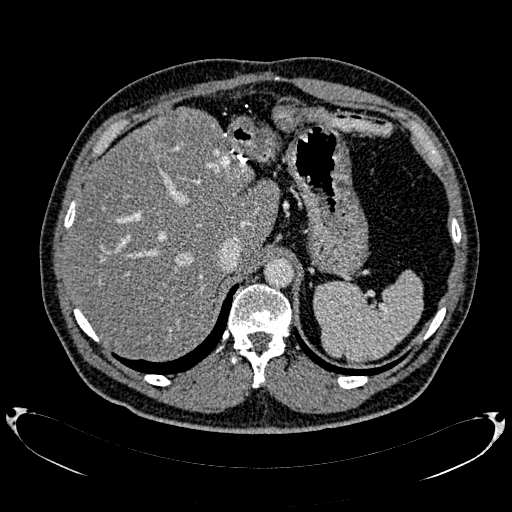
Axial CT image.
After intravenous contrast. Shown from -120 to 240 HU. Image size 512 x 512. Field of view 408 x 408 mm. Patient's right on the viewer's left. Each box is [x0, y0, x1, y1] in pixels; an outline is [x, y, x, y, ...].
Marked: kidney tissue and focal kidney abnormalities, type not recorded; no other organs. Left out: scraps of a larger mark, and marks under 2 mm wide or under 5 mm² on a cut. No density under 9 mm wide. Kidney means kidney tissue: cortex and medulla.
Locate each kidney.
This slice is roughly 4 cm above the level of the kidneys and shows no kidney.
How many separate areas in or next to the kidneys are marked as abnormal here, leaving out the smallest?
None.